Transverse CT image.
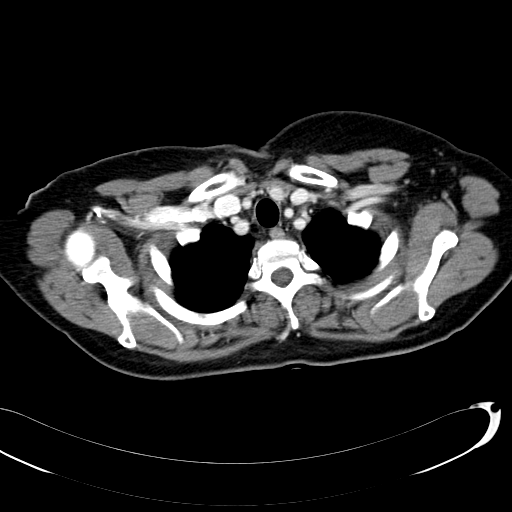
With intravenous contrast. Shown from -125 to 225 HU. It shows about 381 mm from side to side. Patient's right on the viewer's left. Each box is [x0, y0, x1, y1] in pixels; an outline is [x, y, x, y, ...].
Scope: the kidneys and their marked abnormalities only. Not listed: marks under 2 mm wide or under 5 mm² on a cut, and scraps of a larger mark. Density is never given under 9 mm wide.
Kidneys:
No kidney is on this slice, which lies roughly 25 cm above the level of the kidneys.